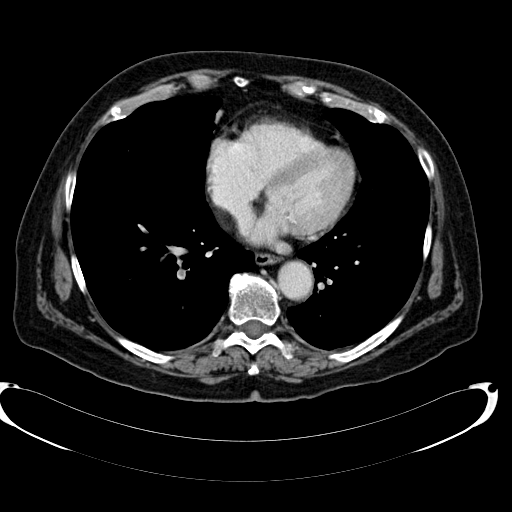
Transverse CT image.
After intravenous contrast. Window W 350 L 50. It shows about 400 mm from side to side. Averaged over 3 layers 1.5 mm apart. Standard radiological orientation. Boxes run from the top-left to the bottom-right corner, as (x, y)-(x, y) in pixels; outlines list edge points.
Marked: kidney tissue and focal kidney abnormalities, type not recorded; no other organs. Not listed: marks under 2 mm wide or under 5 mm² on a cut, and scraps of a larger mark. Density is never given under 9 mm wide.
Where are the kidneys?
The slice lies above the level of the kidneys, by about 10 cm; no kidney tissue is cut.
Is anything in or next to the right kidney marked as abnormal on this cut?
No.
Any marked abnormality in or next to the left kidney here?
No.